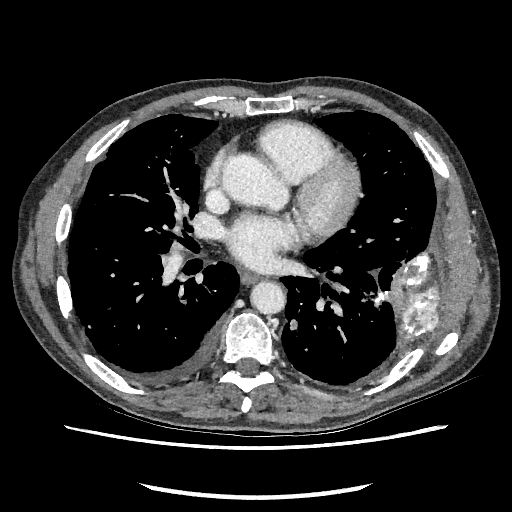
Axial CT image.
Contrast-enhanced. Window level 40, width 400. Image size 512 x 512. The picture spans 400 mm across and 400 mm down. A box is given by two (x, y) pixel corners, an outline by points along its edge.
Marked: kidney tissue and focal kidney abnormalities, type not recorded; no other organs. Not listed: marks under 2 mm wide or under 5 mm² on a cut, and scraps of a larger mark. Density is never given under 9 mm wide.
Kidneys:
The slice lies above the level of the kidneys, by about 10 cm; no kidney tissue is cut.